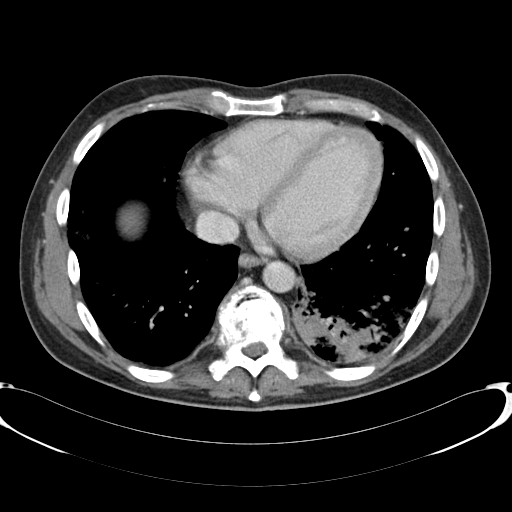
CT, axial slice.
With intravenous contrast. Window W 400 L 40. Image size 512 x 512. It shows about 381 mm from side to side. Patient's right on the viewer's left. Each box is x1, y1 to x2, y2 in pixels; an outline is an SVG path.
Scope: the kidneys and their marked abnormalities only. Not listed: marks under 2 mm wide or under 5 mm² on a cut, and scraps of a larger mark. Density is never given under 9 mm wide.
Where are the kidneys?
The slice lies above the level of the kidneys, by about 6 cm; no kidney tissue is cut.
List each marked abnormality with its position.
None.